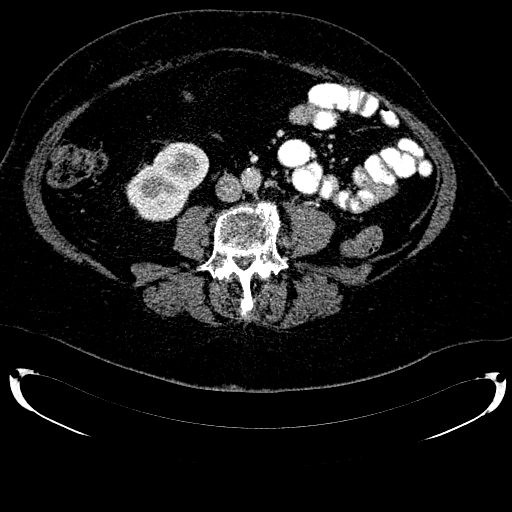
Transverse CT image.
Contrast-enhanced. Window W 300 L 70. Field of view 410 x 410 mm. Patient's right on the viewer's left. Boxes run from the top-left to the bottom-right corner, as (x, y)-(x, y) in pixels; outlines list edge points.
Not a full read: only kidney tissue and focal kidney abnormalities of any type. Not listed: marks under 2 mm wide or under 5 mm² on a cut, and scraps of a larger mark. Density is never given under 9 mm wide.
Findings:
The right renal parenchyma is at (125, 142)-(211, 220). There is no left kidney.
No focal abnormality is marked in the right kidney on this image.